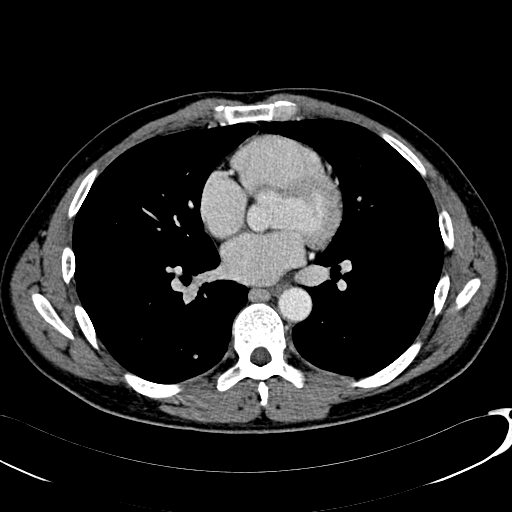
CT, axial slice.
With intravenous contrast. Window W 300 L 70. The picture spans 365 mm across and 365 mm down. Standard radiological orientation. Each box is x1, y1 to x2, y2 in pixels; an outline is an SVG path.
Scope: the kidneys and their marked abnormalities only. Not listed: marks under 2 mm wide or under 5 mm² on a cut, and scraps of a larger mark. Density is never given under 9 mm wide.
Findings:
No kidney is on this slice, which lies about 12 cm above the level of the kidneys.